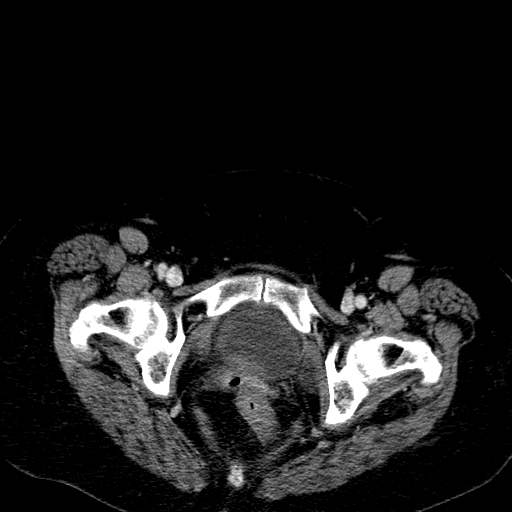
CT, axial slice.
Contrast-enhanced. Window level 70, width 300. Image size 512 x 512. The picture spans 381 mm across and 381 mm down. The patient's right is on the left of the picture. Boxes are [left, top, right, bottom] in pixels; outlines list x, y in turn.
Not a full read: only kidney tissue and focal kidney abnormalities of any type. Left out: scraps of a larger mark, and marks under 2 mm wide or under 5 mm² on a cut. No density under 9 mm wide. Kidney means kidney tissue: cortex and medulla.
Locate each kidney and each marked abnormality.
No kidney is on this slice, which lies roughly 17 cm below the level of the kidneys.